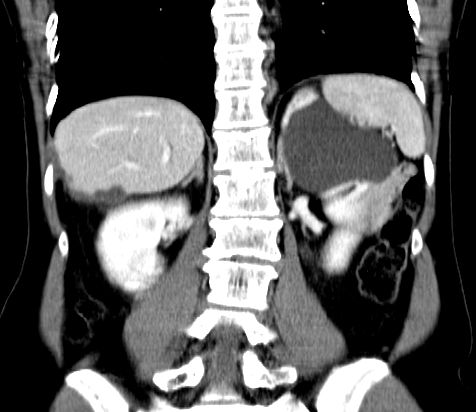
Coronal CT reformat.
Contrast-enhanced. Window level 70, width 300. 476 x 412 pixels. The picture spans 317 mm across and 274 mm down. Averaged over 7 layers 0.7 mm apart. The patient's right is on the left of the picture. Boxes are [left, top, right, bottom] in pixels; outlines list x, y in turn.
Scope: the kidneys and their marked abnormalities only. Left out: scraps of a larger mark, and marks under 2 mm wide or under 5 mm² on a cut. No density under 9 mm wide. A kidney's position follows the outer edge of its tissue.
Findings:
Right kidney [98, 200, 190, 281]. Left kidney tissue: in two parts, outline [340, 230, 347, 230, 352, 234, 355, 239, 355, 245, 349, 254, 349, 259, 346, 266, 342, 270, 339, 271, 328, 270, 325, 265, 325, 253, 327, 251, 327, 248, 333, 239, 333, 237] and outline [338, 200, 353, 201, 356, 203, 357, 205, 357, 218, 353, 223, 336, 223, 328, 216, 326, 212, 326, 206].
No focal lesion is recorded in either kidney on this cut.